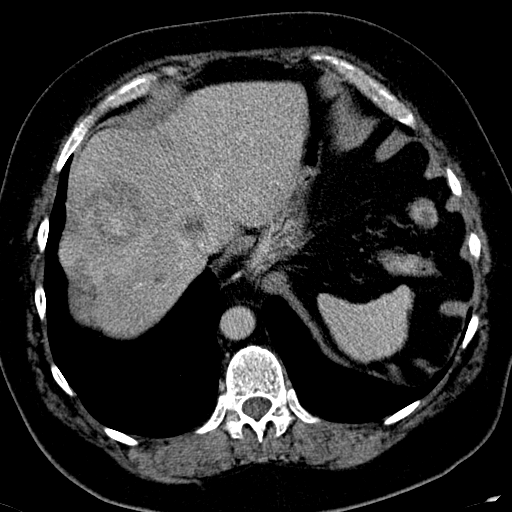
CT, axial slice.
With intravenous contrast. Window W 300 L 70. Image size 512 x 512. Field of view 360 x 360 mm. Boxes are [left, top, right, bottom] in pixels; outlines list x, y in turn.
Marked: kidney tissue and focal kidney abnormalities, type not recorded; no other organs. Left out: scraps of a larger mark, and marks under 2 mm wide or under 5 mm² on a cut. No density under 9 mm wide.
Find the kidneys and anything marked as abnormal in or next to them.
This slice is about 3 cm above the level of the kidneys and shows no kidney.